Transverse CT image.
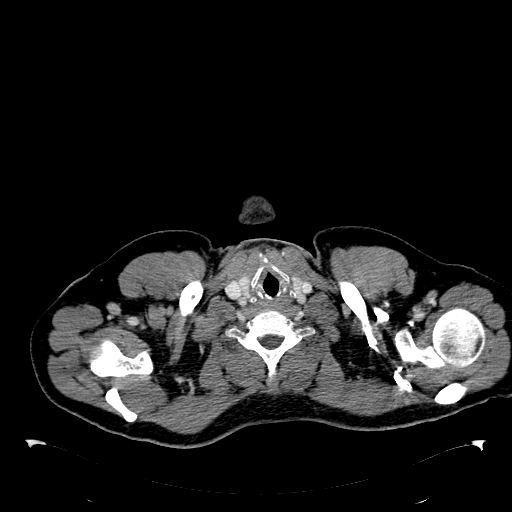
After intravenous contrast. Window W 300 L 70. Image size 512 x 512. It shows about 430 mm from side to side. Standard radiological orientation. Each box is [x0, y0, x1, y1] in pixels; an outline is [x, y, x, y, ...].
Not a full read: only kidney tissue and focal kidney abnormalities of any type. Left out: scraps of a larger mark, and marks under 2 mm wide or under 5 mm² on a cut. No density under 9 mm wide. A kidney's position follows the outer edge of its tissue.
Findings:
No kidney is on this slice, which lies roughly 28 cm above the level of the kidneys.